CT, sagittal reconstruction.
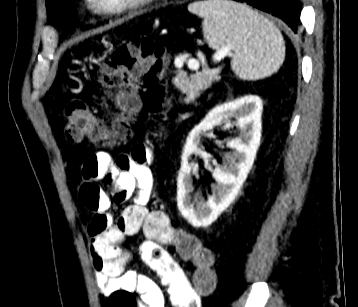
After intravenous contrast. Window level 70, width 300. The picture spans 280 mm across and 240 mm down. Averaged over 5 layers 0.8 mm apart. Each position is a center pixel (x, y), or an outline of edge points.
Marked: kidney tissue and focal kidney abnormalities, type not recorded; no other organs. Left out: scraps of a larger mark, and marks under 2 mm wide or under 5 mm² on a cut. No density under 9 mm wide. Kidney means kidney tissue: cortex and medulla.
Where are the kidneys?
Left kidney tissue: outline (248, 94) (258, 96) (263, 101) (262, 133) (259, 148) (255, 156) (254, 164) (245, 180) (240, 194) (228, 209) (224, 211) (218, 217) (217, 220) (206, 229) (193, 227) (181, 216) (177, 209) (176, 201) (177, 175) (181, 167) (181, 154) (185, 146) (186, 139) (191, 130) (205, 117) (211, 109) (221, 103) (229, 102) (233, 99).
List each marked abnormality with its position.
The left kidney shows no marked focal lesion here.